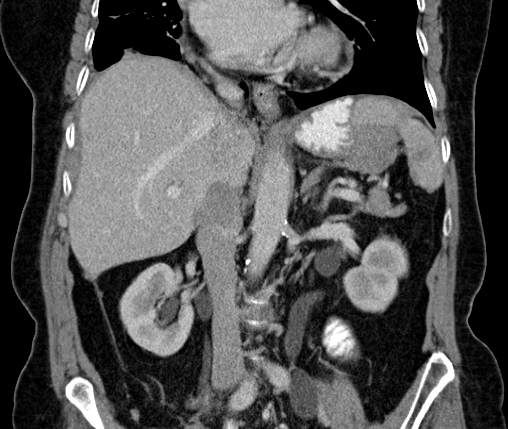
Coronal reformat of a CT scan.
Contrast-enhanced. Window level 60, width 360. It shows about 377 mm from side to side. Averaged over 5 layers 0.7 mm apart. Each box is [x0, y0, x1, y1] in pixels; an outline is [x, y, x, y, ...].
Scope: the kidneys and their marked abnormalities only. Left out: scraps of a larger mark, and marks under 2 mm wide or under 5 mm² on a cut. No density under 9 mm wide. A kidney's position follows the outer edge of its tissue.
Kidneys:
Right kidney tissue: [118, 261, 195, 358]. Left kidney [342, 235, 408, 312].
No abnormality is recorded in either kidney on this cut.